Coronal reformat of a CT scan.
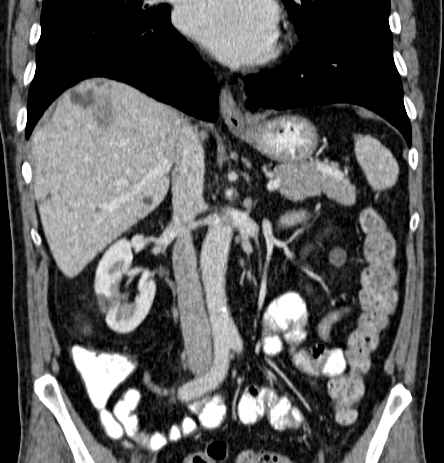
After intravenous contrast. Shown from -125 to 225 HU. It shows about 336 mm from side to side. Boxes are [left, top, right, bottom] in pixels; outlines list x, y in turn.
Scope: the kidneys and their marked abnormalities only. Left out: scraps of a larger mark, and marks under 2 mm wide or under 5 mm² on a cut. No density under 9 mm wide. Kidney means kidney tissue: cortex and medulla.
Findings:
Right kidney tissue: outline [122, 238, 127, 238, 129, 241, 132, 242, 132, 261, 131, 271, 125, 275, 119, 282, 118, 291, 122, 297, 122, 300, 125, 303, 130, 305, 135, 300, 139, 290, 145, 281, 152, 279, 155, 282, 155, 296, 153, 298, 152, 305, 148, 312, 148, 315, 141, 322, 137, 329, 124, 335, 113, 331, 106, 321, 105, 313, 113, 305, 113, 303, 103, 295, 95, 295, 95, 278, 97, 276, 99, 262, 106, 251, 110, 248, 110, 246]. No left kidney tissue is outlined on this cut, only the focal abnormality.
Focal abnormality of the right kidney, lateral lower pole, 15 by 11 mm, at [96, 294, 115, 314]; mean about 30 HU, lower than the kidney tissue beside it (about 120 HU). The left kidney has a focal abnormality of 14 by 13 mm, at [328, 248, 348, 266].
Impression: two marked focal abnormalities on this image.